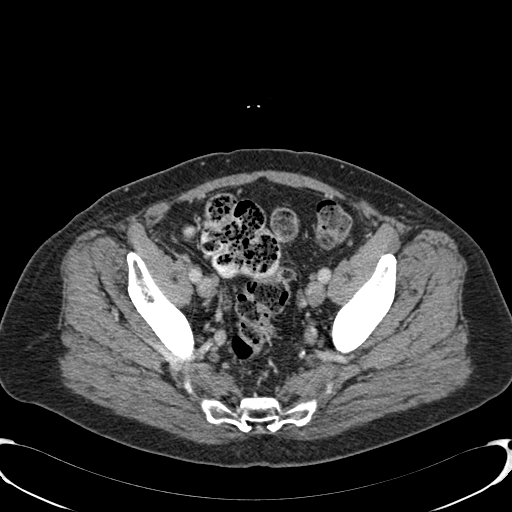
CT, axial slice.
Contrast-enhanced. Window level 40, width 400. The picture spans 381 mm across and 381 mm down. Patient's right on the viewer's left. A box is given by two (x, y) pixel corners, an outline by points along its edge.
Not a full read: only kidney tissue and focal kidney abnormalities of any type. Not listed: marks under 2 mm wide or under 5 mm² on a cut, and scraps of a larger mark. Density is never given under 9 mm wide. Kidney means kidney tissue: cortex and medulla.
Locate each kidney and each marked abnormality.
The slice lies below the level of the kidneys, by roughly 12 cm; no kidney tissue is cut.